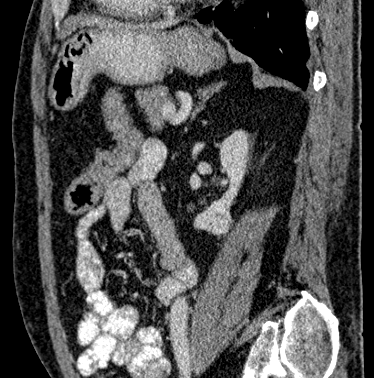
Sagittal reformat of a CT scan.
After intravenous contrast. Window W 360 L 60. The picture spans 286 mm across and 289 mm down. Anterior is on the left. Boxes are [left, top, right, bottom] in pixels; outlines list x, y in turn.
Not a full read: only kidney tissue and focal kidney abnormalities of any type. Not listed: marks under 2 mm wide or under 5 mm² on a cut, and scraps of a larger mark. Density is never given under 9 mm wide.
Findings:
Left kidney tissue: outline [239, 129, 246, 131, 248, 134, 250, 149, 248, 151, 246, 175, 243, 178, 241, 187, 230, 207, 230, 213, 229, 214, 225, 212, 214, 210, 203, 221, 207, 224, 206, 229, 196, 227, 196, 217, 201, 214, 213, 201, 220, 198, 230, 184, 229, 178, 223, 170, 221, 164, 221, 143, 222, 140, 234, 130].
[{"finding": "focal lesion", "kidney": "left", "size": "23 by 21 mm", "density": "attenuation near 120 HU, close to the kidney tissue beside it (about 130 HU)", "location": "outline [212, 210, 226, 212, 231, 215, 233, 220, 229, 233, 226, 235, 221, 236, 220, 238, 215, 235, 209, 233, 206, 230, 207, 226, 203, 222, 206, 215]"}]